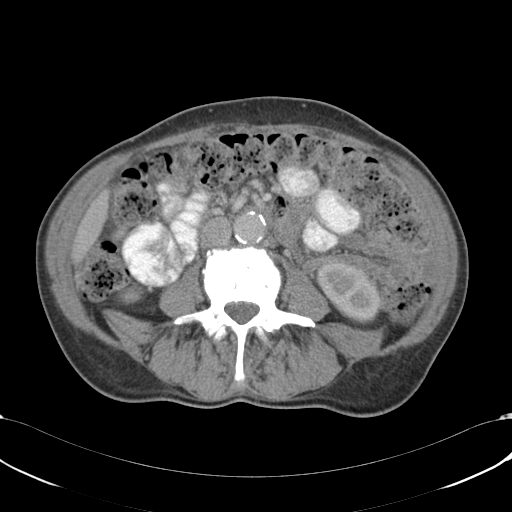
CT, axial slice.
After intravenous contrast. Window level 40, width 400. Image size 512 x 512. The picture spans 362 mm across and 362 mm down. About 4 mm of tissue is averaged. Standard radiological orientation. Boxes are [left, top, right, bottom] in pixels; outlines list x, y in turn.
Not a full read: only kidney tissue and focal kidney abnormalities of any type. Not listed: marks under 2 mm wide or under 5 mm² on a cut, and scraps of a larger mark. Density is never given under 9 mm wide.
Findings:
Right kidney tissue: outline [127, 288, 133, 288, 139, 290, 141, 293, 140, 300, 134, 303, 128, 303, 121, 300, 119, 298, 119, 295, 124, 289]; the slice crosses its lower third. Left kidney tissue: outline [324, 264, 348, 264, 346, 265, 362, 273, 376, 286, 380, 294, 380, 303, 378, 313, 373, 320, 370, 322, 359, 322, 352, 318, 349, 318, 324, 295, 323, 291, 317, 282, 317, 271], cut through its lower third.
The right kidney shows no marked focal abnormality here.